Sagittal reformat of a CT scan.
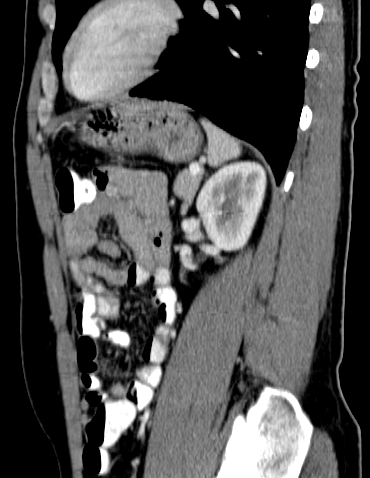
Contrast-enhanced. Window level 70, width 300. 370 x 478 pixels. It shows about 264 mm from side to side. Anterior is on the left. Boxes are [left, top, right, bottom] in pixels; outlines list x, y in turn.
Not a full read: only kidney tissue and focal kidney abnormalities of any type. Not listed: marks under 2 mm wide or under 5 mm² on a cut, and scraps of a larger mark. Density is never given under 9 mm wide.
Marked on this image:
The left renal parenchyma is at [194, 158, 269, 254].
No focal abnormality is marked in the left kidney on this image.